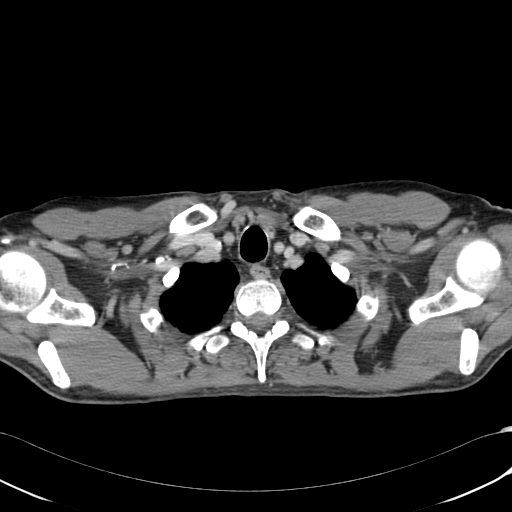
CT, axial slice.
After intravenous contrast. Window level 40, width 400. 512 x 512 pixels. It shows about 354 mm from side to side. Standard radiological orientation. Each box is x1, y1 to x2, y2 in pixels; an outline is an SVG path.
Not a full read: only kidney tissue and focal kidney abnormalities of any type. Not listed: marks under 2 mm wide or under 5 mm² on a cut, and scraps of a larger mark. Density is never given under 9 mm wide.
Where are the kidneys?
This slice is about 29 cm above the level of the kidneys and shows no kidney.
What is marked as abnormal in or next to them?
None.